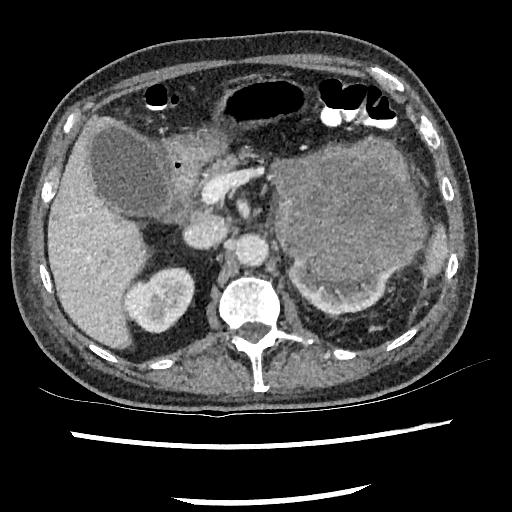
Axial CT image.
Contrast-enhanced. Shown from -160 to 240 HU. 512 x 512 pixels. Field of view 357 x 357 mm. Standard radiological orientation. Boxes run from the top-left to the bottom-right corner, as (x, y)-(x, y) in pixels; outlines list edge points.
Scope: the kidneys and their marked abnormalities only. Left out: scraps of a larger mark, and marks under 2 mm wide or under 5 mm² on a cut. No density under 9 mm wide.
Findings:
The right renal parenchyma is at (123, 268)-(196, 334); the slice crosses its upper pole. Left kidney tissue: outline (295, 257) (298, 257) (302, 264) (311, 272) (317, 274) (322, 278) (364, 278) (392, 270) (398, 266) (402, 267) (389, 278) (384, 294) (375, 304) (368, 309) (362, 309) (359, 312) (343, 313) (340, 316) (328, 316) (330, 315) (320, 310) (319, 308) (309, 302) (301, 296) (294, 288) (290, 278) (290, 271) (294, 265).
The left kidney has a focal lesion of 120 x 104 mm, outline (367, 139) (379, 139) (391, 146) (400, 154) (405, 164) (407, 173) (412, 179) (425, 213) (427, 222) (426, 241) (424, 246) (417, 252) (412, 262) (406, 265) (401, 265) (393, 270) (365, 278) (321, 278) (316, 274) (310, 272) (303, 266) (297, 257) (285, 253) (277, 240) (277, 218) (279, 214) (280, 199) (278, 192) (279, 191) (270, 176) (270, 170) (271, 167) (278, 161) (298, 159) (309, 154) (319, 152) (325, 147) (332, 144) (347, 147); about 50 HU inside, similar to the adjacent parenchyma (35 HU).
No focal lesion is recorded in the right kidney on this cut.